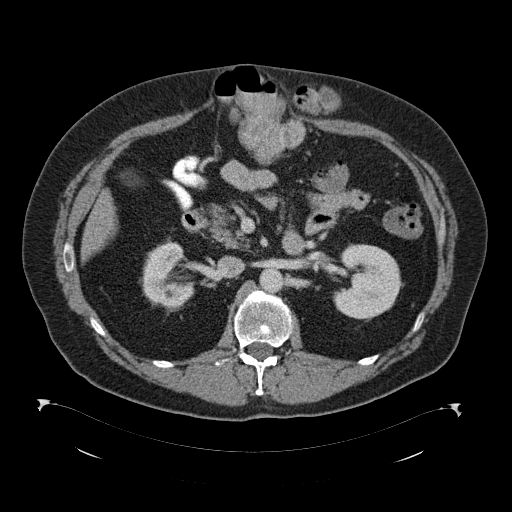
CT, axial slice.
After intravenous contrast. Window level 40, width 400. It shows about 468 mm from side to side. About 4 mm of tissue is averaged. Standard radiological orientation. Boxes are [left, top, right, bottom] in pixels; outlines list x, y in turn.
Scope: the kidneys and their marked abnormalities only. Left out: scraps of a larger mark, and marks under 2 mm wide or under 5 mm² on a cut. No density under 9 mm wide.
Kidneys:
The right renal parenchyma is at [141, 241, 195, 309]. Left kidney [331, 243, 402, 321], at the level of its mid portion.
No focal abnormality is marked in either kidney on this image.